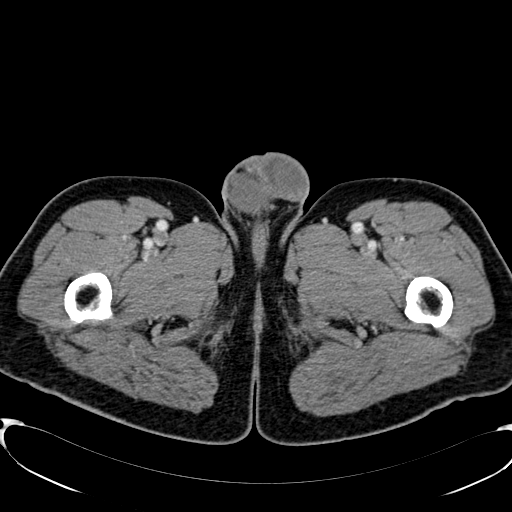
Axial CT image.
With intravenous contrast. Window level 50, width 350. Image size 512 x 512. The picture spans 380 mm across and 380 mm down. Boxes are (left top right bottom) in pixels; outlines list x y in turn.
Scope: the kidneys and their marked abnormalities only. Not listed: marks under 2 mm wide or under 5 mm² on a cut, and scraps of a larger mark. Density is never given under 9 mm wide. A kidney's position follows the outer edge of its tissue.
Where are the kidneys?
No kidney is on this slice, which lies roughly 26 cm below the level of the kidney.
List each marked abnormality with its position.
None.